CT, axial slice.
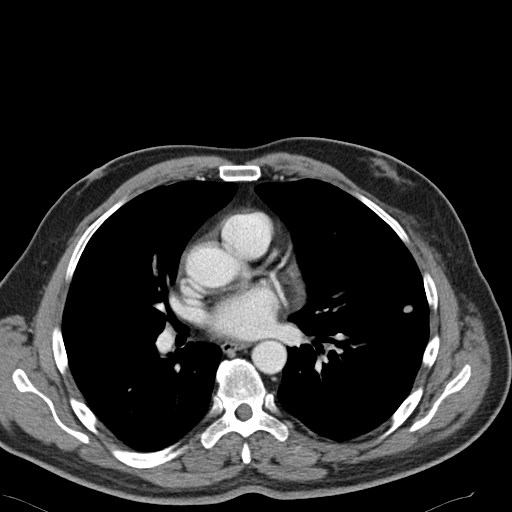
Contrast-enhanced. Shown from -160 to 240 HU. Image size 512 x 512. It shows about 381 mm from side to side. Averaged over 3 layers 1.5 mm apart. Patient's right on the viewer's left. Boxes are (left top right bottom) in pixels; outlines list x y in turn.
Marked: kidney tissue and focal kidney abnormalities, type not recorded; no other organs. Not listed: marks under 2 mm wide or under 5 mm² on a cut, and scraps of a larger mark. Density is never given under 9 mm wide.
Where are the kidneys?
The slice lies above the level of the kidneys, by about 13 cm; no kidney tissue is cut.
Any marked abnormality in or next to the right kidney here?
No.
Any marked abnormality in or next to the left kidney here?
No.